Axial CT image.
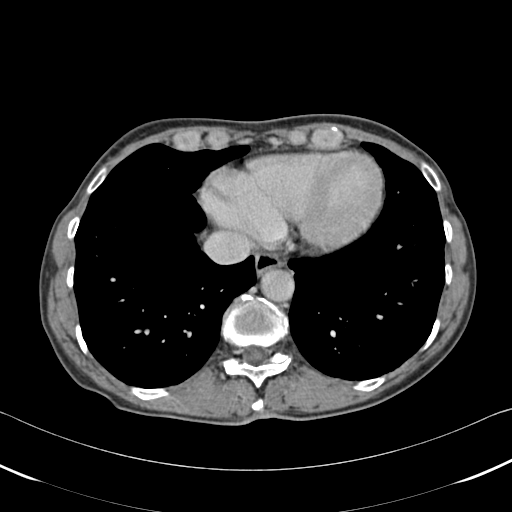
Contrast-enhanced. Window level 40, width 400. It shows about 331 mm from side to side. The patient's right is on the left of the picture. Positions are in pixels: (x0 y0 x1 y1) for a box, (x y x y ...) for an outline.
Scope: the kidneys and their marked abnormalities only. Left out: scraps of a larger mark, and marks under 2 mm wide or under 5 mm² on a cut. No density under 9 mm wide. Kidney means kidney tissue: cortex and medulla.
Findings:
No kidney is on this slice, which lies roughly 6 cm above the level of the kidneys.